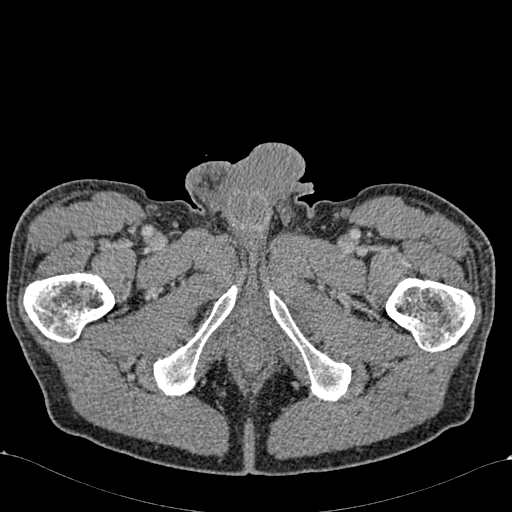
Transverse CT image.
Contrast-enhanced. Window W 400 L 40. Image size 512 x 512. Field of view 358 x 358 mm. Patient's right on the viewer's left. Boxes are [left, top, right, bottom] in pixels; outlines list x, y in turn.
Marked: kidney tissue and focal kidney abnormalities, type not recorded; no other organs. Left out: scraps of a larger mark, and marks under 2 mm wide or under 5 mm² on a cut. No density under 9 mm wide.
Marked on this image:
The slice lies below the level of the kidney, by about 22 cm; no kidney tissue is cut.